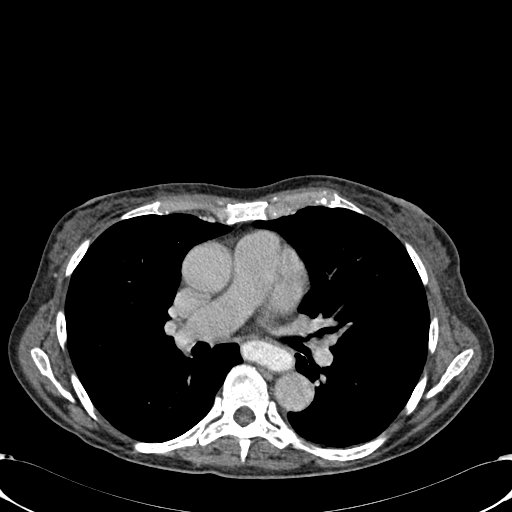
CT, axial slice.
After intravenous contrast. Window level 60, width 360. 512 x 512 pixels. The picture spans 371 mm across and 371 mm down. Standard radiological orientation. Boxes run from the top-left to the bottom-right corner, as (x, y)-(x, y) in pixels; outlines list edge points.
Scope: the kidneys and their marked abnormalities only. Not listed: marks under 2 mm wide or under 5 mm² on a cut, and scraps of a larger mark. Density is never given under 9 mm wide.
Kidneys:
This slice is about 18 cm above the level of the kidneys and shows no kidney.